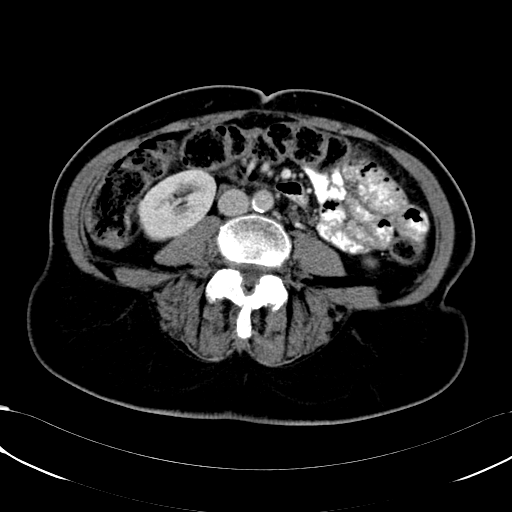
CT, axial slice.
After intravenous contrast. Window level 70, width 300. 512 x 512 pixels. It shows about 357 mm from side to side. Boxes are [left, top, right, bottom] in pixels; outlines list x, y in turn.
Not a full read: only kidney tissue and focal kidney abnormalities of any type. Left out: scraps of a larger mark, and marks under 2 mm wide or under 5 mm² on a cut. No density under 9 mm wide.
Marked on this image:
Right kidney [137, 167, 218, 242], cut through its lower pole. Left kidney [362, 256, 379, 270].
Abnormality of the right kidney, lateral part, 0.6 x 0.4 cm, at [133, 212, 141, 223].
The left kidney shows no marked abnormality here.